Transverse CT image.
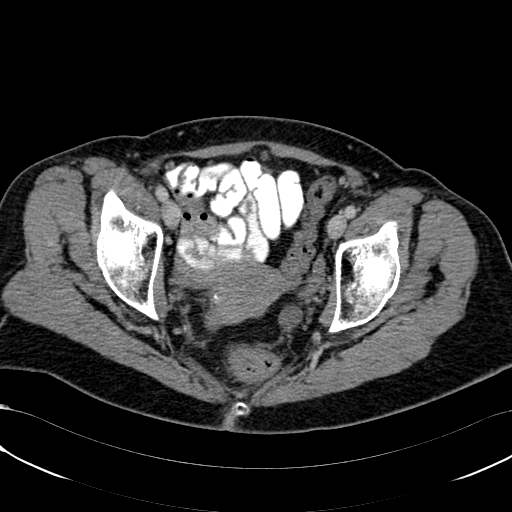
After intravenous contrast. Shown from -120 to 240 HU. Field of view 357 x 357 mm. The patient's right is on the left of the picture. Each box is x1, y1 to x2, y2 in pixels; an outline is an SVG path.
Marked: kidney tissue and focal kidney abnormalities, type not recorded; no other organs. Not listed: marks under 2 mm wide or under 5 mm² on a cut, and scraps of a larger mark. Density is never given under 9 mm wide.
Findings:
This slice is roughly 11 cm below the level of the kidneys and shows no kidney.